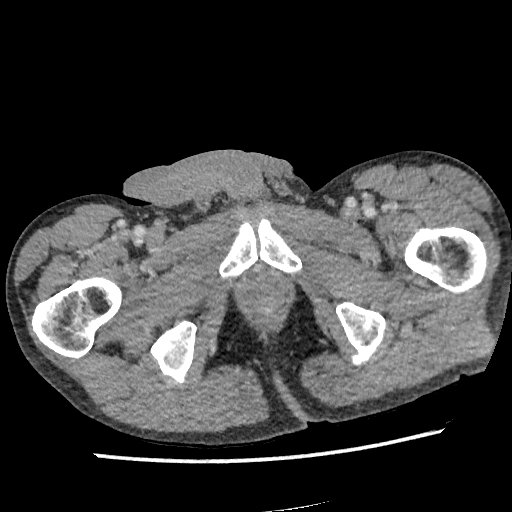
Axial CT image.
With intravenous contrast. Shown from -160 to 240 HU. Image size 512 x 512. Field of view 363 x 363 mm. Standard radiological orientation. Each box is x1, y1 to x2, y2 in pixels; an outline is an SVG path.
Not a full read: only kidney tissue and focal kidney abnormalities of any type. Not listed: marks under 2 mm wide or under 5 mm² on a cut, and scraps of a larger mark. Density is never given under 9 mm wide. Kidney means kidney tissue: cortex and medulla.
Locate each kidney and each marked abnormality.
No kidney is on this slice, which lies about 19 cm below the level of the kidneys.